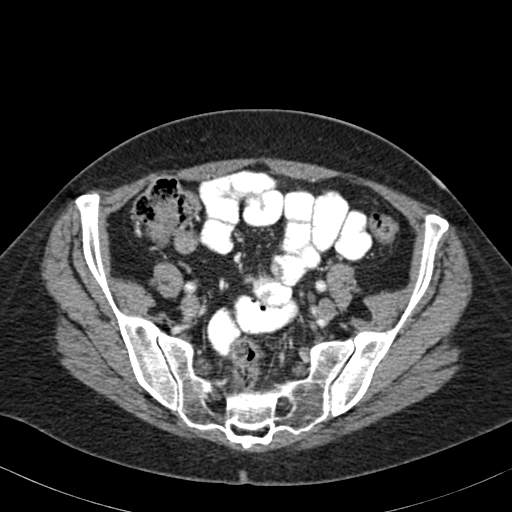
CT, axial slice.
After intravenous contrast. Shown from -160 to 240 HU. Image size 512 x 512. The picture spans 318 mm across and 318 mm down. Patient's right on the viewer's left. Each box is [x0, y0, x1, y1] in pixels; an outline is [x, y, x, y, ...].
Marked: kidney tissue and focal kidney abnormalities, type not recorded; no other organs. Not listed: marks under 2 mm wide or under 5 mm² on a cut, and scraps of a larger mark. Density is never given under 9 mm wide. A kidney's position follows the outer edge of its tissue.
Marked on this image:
This slice is roughly 11 cm below the level of the kidneys and shows no kidney.